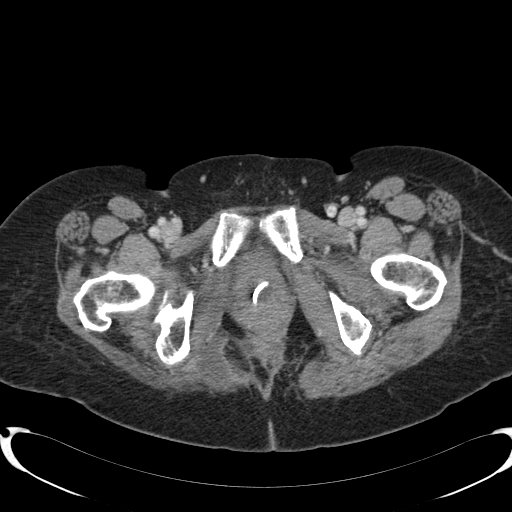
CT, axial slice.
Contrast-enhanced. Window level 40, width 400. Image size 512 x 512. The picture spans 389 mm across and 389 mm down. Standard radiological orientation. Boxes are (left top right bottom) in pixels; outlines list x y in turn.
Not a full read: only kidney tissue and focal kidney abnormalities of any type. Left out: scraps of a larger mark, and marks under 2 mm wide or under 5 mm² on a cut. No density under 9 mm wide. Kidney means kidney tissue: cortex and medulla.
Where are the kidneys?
The slice lies below the level of the kidneys, by roughly 20 cm; no kidney tissue is cut.
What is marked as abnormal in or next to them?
None.